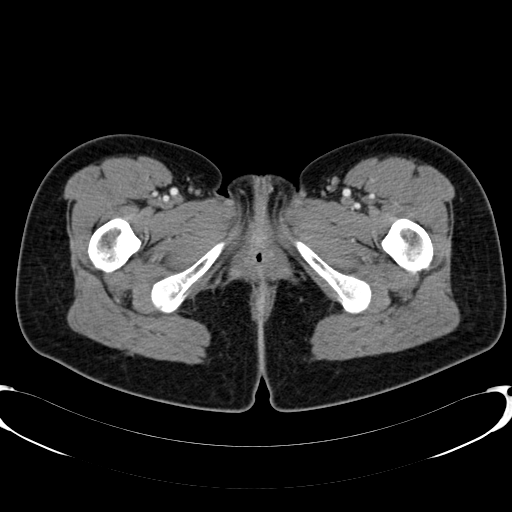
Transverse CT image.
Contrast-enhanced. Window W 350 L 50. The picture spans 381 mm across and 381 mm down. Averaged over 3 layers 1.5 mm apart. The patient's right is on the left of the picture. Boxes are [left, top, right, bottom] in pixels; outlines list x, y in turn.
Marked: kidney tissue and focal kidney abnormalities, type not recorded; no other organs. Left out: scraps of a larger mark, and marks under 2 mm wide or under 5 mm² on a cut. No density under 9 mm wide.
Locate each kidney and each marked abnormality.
The slice lies below the level of the kidneys, by roughly 21 cm; no kidney tissue is cut.